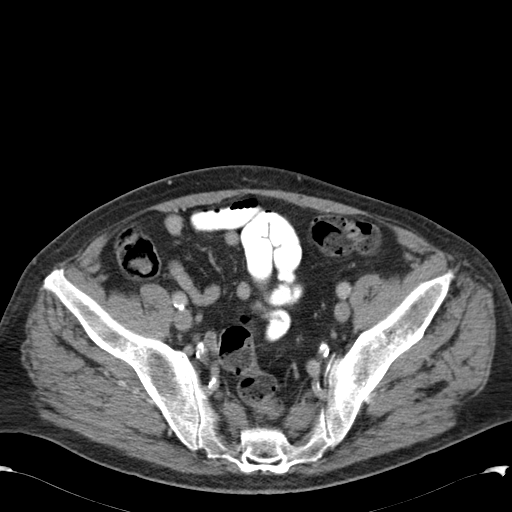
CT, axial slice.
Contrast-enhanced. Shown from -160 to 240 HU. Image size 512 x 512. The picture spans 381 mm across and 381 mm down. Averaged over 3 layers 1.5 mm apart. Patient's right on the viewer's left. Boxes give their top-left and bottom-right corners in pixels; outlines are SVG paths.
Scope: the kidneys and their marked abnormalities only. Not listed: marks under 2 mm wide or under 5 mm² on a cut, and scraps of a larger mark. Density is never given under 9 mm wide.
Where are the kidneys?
The slice lies below the level of the kidneys, by about 12 cm; no kidney tissue is cut.
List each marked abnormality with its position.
None.